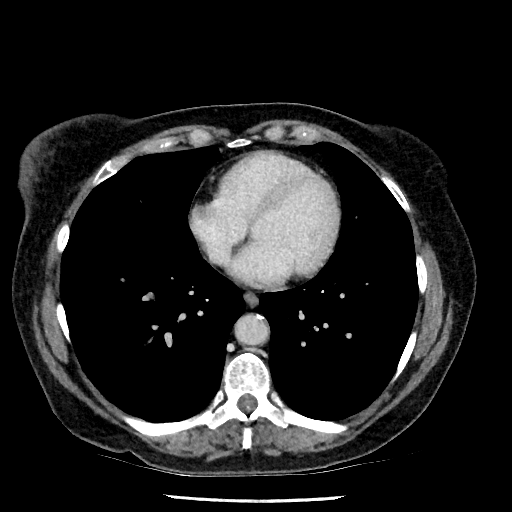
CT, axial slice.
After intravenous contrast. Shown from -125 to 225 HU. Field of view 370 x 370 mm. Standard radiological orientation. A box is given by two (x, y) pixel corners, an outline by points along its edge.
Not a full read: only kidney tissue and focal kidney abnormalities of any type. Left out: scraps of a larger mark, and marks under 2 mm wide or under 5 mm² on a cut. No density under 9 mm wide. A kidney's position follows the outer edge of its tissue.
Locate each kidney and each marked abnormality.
This slice is roughly 9 cm above the level of the kidneys and shows no kidney.